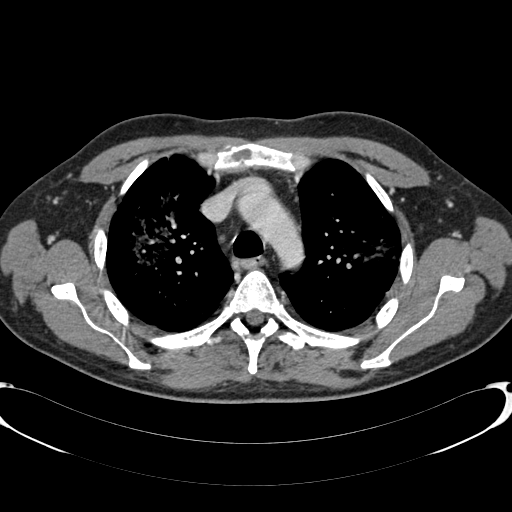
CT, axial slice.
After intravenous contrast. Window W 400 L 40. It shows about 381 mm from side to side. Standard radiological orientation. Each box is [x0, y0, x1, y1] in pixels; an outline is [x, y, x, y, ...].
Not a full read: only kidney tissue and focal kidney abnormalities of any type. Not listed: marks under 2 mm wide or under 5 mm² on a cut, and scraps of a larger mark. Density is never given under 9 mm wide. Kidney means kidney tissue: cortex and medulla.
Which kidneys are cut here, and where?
This slice is roughly 18 cm above the level of the kidneys and shows no kidney.
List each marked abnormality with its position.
None.